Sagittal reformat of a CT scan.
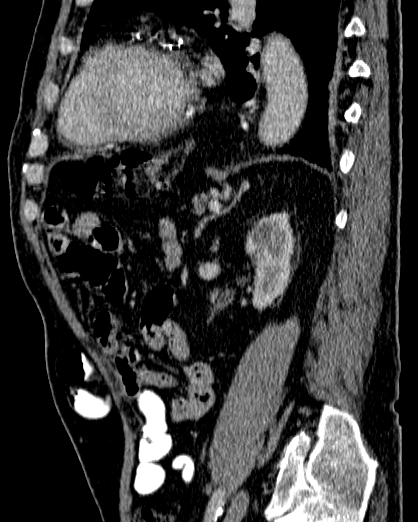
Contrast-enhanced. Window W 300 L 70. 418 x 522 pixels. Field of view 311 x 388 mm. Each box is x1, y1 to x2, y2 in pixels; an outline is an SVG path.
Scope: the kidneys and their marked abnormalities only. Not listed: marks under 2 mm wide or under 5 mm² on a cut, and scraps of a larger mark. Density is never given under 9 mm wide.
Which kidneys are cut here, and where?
The left renal parenchyma is at x1=244 y1=210 x2=295 y2=310.
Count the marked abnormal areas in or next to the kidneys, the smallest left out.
None.
No focal abnormality is marked in the left kidney on this image.